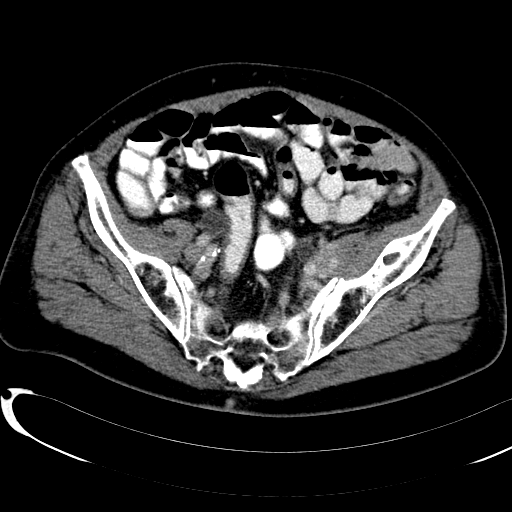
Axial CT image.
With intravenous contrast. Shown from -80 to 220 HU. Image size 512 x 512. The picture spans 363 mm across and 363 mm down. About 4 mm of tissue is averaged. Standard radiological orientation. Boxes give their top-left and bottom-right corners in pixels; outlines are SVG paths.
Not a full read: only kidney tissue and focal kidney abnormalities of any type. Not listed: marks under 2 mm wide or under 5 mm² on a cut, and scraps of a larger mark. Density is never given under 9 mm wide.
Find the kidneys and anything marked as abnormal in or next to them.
No kidney is on this slice, which lies roughly 6 cm below the level of the kidneys.